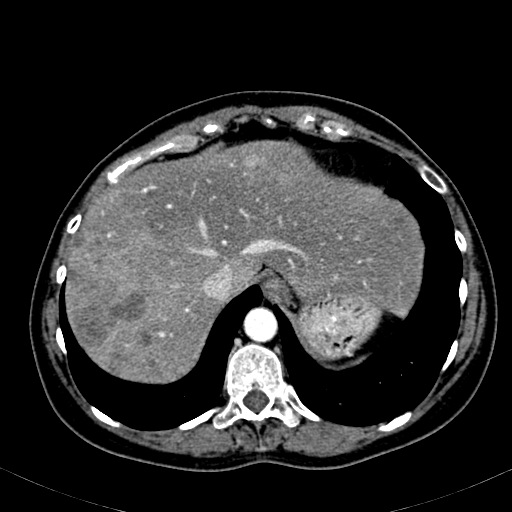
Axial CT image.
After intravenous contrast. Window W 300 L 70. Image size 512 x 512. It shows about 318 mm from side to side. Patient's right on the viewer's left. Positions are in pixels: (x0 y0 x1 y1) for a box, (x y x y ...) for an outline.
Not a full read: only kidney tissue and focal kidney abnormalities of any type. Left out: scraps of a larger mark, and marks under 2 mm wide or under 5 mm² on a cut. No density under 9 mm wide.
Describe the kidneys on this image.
No kidney is on this slice, which lies about 3 cm above the level of the kidneys.